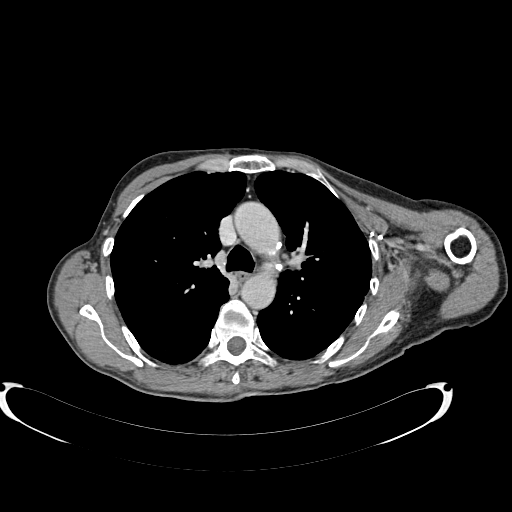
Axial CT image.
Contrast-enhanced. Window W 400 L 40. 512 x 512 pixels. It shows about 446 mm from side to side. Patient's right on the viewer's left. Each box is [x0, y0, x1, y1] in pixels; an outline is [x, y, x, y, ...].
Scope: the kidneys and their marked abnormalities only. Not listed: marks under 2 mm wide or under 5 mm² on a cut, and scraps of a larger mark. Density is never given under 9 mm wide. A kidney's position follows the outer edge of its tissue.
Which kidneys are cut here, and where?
No kidney is on this slice, which lies about 20 cm above the level of the kidneys.
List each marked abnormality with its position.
None.